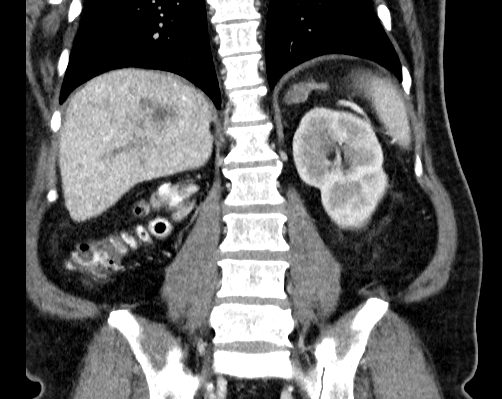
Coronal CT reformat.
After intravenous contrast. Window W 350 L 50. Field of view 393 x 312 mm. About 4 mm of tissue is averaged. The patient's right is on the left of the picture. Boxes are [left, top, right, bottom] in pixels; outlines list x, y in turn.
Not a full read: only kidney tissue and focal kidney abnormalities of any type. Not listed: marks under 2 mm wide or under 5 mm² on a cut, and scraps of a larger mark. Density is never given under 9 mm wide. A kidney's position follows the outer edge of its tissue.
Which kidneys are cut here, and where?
No right kidney on this image. Left kidney tissue: [291, 107, 389, 227].
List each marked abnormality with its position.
No focal abnormality is marked in the left kidney on this image.